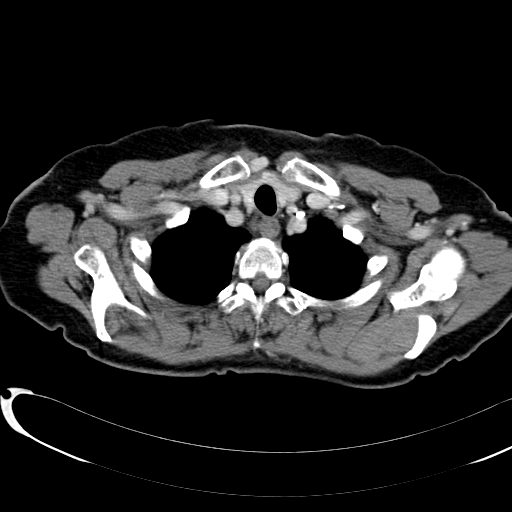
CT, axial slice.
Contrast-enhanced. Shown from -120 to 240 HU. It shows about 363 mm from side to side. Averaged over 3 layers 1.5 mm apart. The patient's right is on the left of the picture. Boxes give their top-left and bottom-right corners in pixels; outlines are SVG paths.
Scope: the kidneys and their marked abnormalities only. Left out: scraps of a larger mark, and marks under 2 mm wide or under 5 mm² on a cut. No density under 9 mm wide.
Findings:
This slice is roughly 24 cm above the level of the kidneys and shows no kidney.